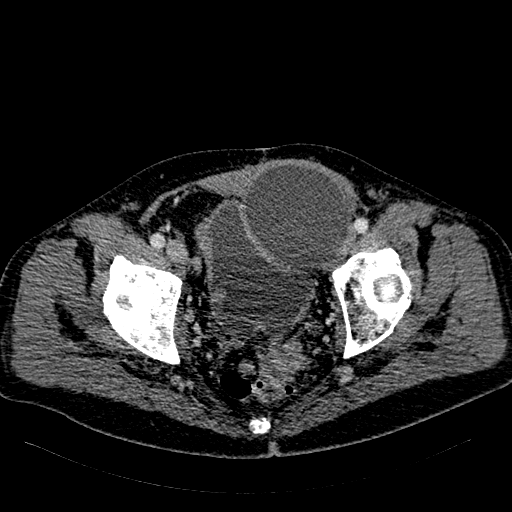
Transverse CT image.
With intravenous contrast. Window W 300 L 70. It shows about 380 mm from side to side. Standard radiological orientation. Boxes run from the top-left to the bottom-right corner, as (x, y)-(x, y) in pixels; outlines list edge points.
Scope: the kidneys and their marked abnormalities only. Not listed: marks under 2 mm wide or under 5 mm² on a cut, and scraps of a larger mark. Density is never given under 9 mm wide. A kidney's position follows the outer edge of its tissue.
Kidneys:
This slice is about 14 cm below the level of the kidneys and shows no kidney.